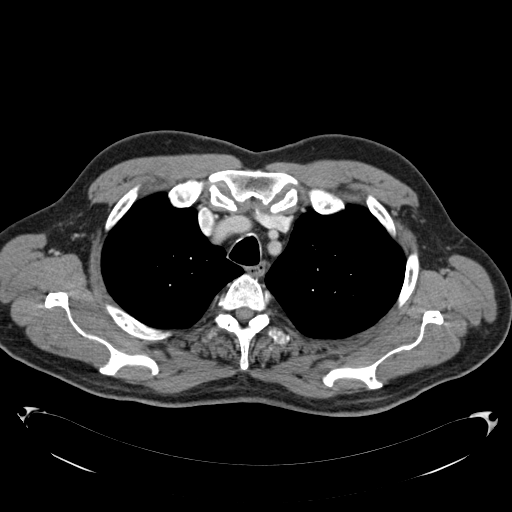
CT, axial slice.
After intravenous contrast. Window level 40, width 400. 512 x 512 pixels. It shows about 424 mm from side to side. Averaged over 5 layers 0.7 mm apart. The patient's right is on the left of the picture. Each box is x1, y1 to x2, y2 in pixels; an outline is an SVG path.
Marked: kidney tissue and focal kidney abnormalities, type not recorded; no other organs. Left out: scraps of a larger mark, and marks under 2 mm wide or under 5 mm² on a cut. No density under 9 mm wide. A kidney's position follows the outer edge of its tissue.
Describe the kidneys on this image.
The slice lies above the level of the kidney, by roughly 23 cm; no kidney tissue is cut.